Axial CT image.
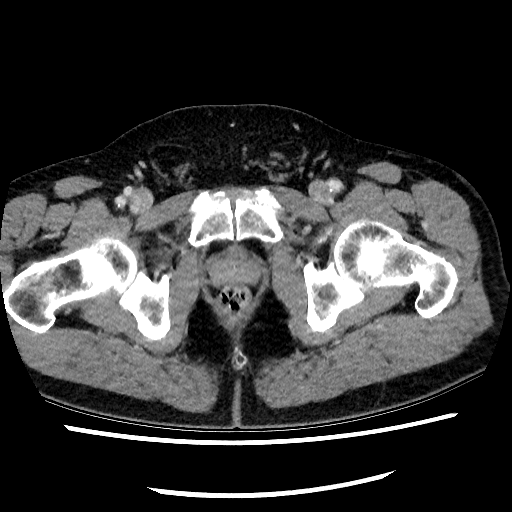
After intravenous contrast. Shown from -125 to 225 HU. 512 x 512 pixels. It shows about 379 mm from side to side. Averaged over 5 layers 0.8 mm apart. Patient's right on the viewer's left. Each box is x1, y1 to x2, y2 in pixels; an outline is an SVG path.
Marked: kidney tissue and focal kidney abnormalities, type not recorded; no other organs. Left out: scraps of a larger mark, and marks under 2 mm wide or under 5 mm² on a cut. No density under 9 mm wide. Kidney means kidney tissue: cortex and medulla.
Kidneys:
This slice is about 21 cm below the level of the kidneys and shows no kidney.